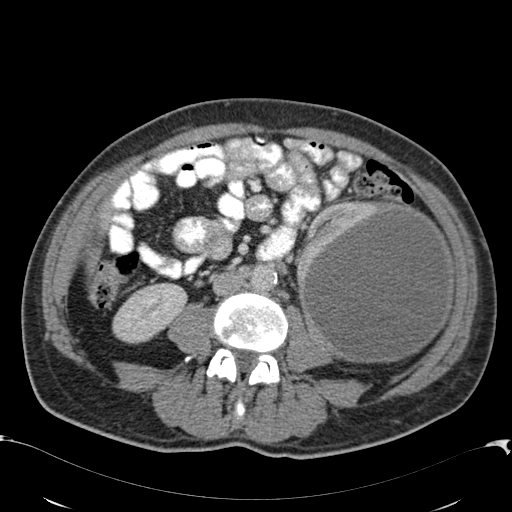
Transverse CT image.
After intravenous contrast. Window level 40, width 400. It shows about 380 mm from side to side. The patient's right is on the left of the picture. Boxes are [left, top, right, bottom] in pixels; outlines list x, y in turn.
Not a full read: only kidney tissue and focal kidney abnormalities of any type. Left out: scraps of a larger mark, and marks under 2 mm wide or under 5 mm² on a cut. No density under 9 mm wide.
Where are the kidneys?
Right kidney [111, 281, 189, 344]; the slice crosses its lower pole. Left kidney tissue: outline [361, 201, 389, 201, 392, 205, 380, 208, 369, 217, 353, 225, 316, 252, 308, 263, 305, 284, 305, 305, 312, 324, 321, 336, 328, 341, 341, 355, 354, 361, 349, 362, 338, 359, 325, 353, 313, 338, 303, 316, 300, 305, 300, 300, 297, 292, 297, 271, 301, 262, 306, 235, 317, 216, 327, 208].
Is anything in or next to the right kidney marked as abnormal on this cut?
No. No focal abnormality is marked in the right kidney on this image.
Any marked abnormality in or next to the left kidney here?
Yes. 121 mm lesion of the left kidney, outline [392, 204, 403, 205, 419, 212, 434, 221, 439, 227, 447, 242, 449, 256, 452, 263, 452, 306, 443, 327, 435, 340, 422, 351, 409, 357, 391, 362, 357, 362, 340, 355, 327, 341, 321, 337, 312, 325, 305, 306, 305, 283, 307, 265, 313, 254, 329, 241, 344, 232, 355, 223, 368, 217, 379, 208]; attenuation near 15 HU, close to water in density.